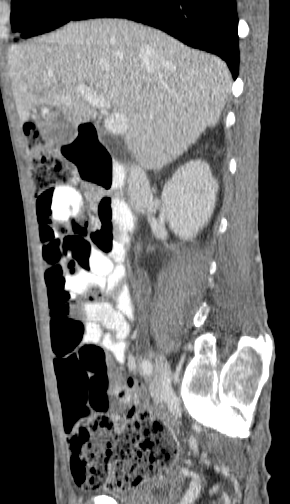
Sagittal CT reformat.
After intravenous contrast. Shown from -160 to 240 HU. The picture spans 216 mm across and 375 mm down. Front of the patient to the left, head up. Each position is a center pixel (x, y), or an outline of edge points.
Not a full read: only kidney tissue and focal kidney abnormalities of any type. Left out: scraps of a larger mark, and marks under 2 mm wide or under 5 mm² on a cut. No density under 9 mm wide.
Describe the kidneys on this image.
Right kidney tissue: outline (194, 159) (199, 159) (207, 163) (210, 172) (213, 176) (213, 180) (217, 182) (215, 187) (217, 190) (211, 216) (206, 222) (203, 222) (202, 225) (199, 228) (197, 228) (193, 234) (185, 238) (183, 236) (175, 234) (173, 229) (170, 227) (170, 223) (165, 212) (165, 201) (161, 195) (166, 184) (169, 182) (176, 171) (180, 167).
No focal abnormality is marked in the right kidney on this image.